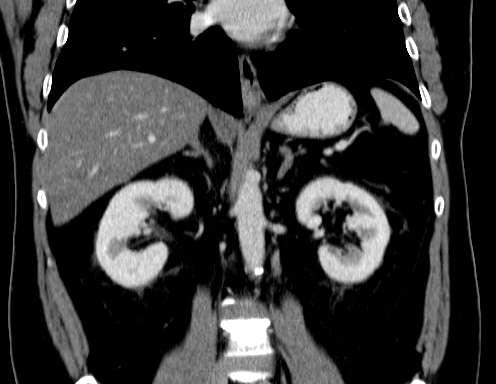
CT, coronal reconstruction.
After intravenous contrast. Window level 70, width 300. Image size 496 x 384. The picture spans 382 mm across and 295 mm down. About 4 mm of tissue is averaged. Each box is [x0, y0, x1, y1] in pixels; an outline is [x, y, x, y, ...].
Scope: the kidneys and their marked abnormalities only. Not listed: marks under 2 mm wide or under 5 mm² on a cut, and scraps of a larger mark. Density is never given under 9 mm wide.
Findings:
The right renal parenchyma is at [93, 175, 196, 290]. The left renal parenchyma is at [294, 176, 392, 285].
No focal abnormality is marked in either kidney on this image.